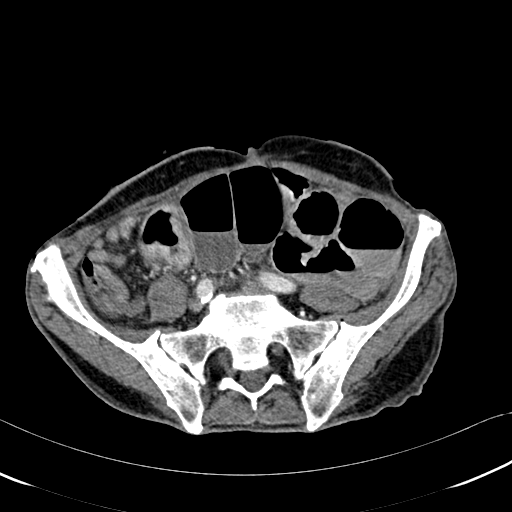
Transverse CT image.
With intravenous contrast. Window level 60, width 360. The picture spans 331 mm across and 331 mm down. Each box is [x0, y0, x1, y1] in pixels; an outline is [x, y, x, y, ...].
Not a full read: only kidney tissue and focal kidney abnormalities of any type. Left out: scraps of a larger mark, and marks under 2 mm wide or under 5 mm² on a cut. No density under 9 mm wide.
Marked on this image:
The slice lies below the level of the kidneys, by roughly 10 cm; no kidney tissue is cut.